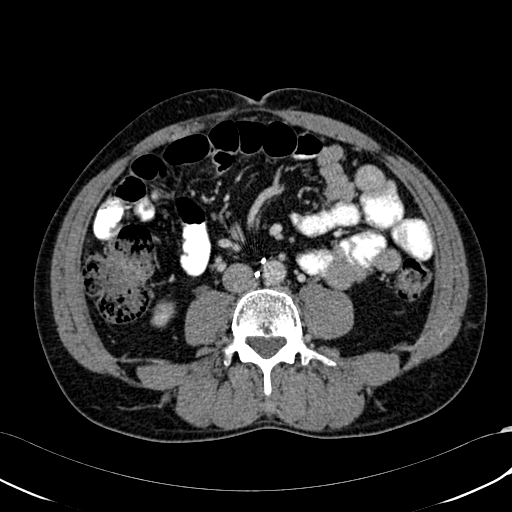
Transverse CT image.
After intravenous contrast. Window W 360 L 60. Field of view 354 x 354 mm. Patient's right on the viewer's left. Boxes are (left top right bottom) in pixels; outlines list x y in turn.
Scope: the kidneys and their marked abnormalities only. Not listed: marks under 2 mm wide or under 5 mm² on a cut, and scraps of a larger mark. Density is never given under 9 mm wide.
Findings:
The right renal parenchyma is at (152 300 176 328), at the level of its lower third. No left kidney on this image.
No abnormality is recorded in the right kidney on this cut.